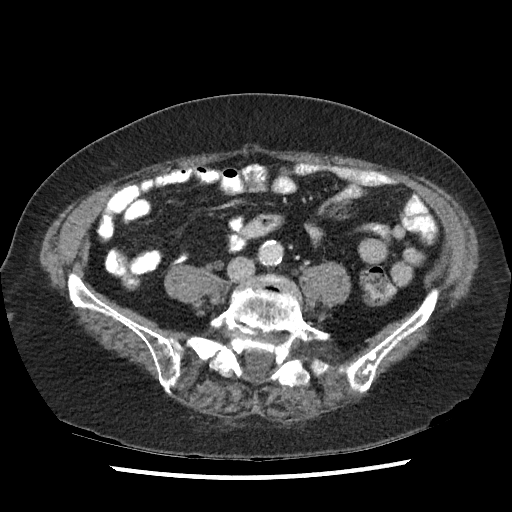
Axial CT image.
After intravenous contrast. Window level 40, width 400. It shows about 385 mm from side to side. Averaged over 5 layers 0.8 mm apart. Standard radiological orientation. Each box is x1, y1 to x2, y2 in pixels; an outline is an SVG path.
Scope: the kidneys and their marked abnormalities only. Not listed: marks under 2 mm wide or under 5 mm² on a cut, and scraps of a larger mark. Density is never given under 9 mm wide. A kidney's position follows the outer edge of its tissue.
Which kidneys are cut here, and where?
No kidney is on this slice, which lies about 5 cm below the level of the kidneys.
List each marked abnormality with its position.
None.